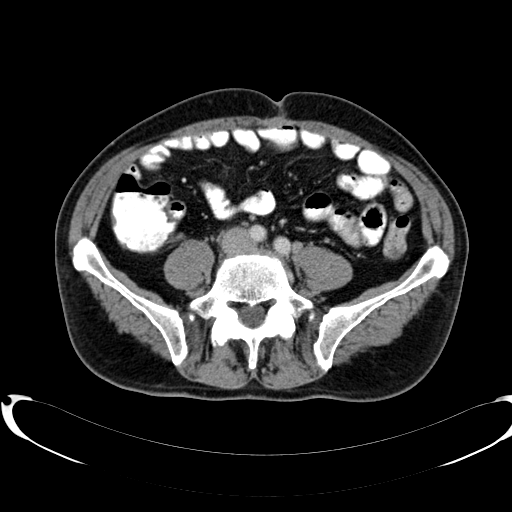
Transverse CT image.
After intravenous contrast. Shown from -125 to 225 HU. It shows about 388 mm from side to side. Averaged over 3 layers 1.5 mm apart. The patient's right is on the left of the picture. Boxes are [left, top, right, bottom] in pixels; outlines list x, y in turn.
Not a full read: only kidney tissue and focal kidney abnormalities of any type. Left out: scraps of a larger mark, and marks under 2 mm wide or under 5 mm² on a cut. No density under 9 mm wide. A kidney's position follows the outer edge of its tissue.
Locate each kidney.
The slice lies below the level of the kidneys, by roughly 3 cm; no kidney tissue is cut.
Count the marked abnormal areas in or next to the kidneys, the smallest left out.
None.